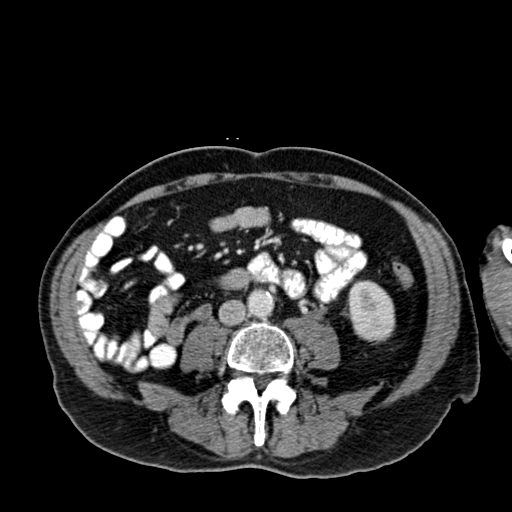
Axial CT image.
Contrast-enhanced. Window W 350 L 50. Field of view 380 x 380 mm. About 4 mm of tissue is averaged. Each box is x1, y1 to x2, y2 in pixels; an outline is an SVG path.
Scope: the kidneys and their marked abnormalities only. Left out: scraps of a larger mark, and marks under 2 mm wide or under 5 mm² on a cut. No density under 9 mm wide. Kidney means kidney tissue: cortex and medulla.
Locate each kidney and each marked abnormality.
The right kidney is not seen on this cut. The left renal parenchyma is at x1=346 y1=278 x2=398 y2=346; the slice crosses its lower pole.
The left kidney shows no marked focal lesion here.